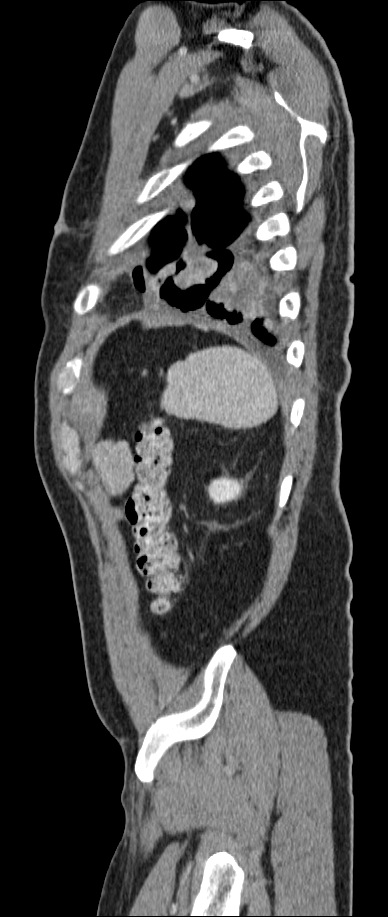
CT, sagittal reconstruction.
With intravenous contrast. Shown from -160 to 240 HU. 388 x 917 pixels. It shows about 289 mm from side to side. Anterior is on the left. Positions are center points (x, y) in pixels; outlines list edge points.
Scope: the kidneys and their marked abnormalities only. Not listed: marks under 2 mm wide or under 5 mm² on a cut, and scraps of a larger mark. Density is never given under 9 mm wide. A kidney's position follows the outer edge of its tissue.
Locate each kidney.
Left kidney tissue: outline (213, 478) (232, 478) (239, 482) (243, 482) (245, 486) (240, 490) (240, 495) (233, 502) (230, 504) (217, 504) (208, 497) (209, 495) (207, 493) (209, 484) (212, 481).
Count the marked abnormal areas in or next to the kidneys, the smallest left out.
None.
The left kidney shows no marked focal lesion here.